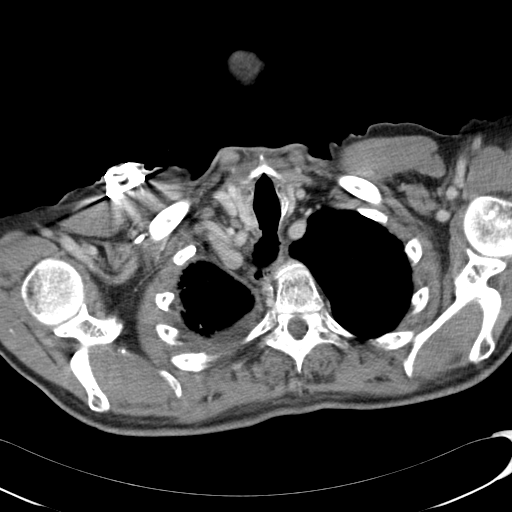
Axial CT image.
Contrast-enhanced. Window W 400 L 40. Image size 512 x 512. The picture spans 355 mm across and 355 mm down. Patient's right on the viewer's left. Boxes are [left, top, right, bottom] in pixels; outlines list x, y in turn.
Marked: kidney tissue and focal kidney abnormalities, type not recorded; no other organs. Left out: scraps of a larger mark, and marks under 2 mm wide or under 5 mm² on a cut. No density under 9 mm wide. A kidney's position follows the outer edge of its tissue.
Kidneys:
No kidney is on this slice, which lies roughly 24 cm above the level of the kidneys.